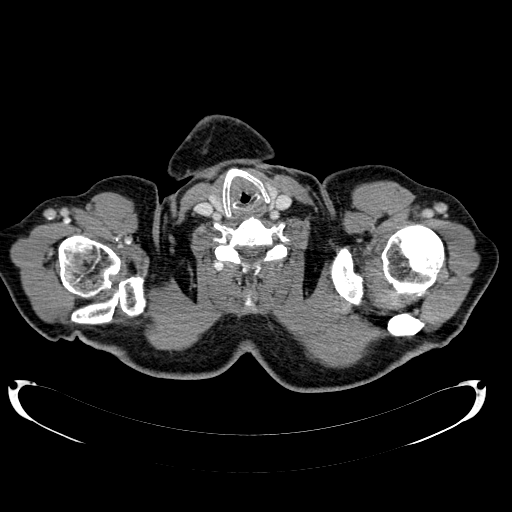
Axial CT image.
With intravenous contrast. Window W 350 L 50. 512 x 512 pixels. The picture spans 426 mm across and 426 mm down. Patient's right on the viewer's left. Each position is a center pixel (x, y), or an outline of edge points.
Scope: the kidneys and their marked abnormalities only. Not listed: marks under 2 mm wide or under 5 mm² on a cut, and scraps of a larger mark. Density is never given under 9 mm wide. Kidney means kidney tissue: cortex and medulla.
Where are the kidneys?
The slice lies above the level of the kidneys, by about 30 cm; no kidney tissue is cut.
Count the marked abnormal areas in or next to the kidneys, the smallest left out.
None.